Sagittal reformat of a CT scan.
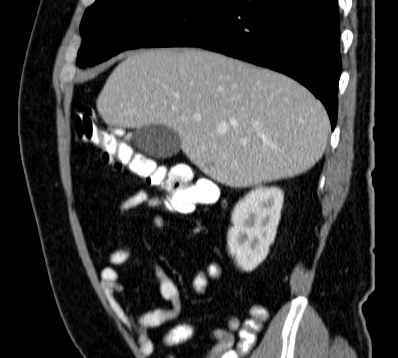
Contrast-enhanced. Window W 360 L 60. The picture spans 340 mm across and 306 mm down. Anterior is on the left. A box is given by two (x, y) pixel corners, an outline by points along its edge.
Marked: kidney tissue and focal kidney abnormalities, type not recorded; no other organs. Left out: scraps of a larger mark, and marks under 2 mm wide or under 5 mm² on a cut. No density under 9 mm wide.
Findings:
Right kidney tissue: (226, 185)-(285, 272).